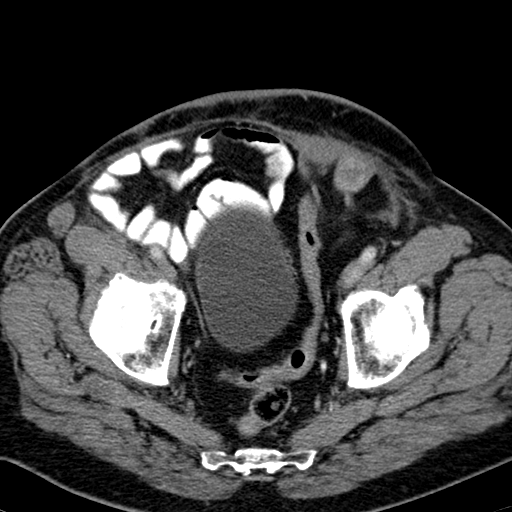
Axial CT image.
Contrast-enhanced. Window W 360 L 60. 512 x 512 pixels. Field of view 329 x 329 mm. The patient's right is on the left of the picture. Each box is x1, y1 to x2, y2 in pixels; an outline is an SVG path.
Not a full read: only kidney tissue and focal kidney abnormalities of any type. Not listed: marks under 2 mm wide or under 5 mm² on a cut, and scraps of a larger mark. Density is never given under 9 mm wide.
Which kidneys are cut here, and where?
The slice lies below the level of the kidneys, by about 13 cm; no kidney tissue is cut.
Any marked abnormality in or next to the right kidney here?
No.
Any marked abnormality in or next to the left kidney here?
No.